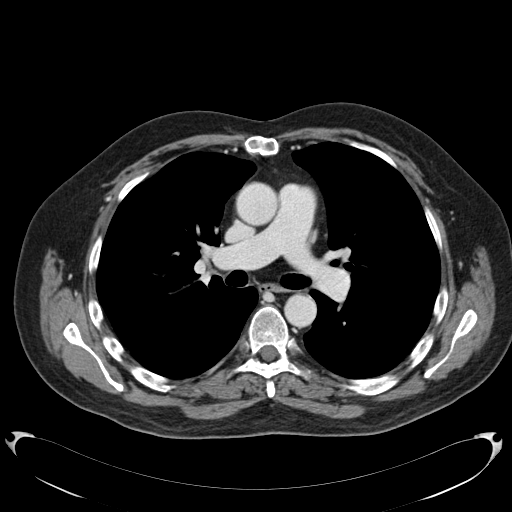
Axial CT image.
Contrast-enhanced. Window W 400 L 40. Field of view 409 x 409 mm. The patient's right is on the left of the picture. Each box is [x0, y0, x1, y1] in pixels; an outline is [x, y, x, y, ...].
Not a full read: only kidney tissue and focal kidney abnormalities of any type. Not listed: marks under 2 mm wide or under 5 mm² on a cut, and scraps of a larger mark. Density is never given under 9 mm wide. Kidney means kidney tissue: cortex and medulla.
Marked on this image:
The slice lies above the level of the kidneys, by roughly 13 cm; no kidney tissue is cut.